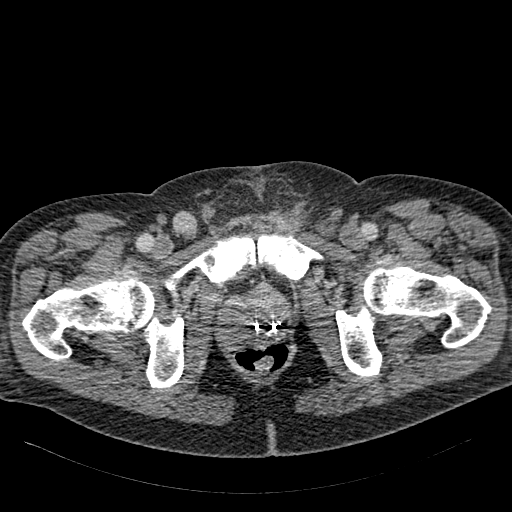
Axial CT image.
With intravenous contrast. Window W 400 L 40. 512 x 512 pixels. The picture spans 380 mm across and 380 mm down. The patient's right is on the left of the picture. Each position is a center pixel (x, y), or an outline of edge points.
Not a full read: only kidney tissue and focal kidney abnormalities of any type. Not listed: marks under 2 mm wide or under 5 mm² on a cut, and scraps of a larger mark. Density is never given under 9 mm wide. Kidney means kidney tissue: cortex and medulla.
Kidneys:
This slice is roughly 19 cm below the level of the kidneys and shows no kidney.